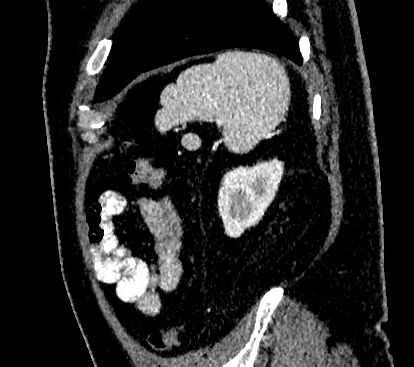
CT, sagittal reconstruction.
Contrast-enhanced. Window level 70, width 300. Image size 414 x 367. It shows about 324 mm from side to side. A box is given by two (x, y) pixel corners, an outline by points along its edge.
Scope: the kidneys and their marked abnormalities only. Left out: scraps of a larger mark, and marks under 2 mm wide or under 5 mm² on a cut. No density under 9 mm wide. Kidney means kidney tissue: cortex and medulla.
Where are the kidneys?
The left renal parenchyma is at (217, 159)-(285, 238).
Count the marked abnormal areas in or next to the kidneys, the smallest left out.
None.
No lesion is recorded in the left kidney on this cut.